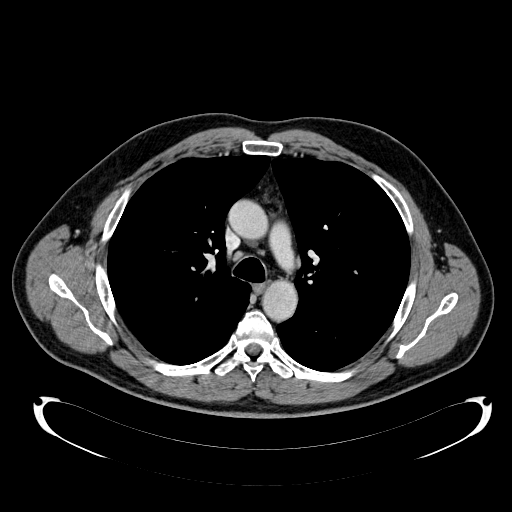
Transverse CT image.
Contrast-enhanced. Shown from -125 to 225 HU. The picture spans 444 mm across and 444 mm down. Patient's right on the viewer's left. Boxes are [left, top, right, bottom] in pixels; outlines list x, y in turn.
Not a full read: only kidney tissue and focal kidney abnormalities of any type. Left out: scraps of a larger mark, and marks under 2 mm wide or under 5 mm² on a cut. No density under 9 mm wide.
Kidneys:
This slice is about 19 cm above the level of the kidneys and shows no kidney.